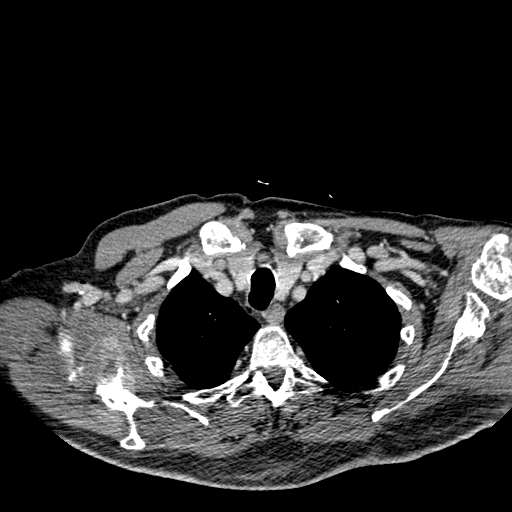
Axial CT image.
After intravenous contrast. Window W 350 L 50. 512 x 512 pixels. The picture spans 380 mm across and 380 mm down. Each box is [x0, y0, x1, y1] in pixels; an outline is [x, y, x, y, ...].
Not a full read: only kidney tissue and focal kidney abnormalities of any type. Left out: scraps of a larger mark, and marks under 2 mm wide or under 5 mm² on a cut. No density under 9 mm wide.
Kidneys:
The slice lies above the level of the kidney, by about 24 cm; no kidney tissue is cut.